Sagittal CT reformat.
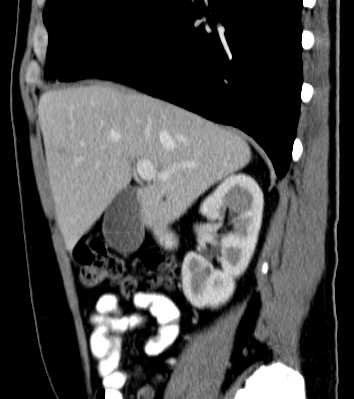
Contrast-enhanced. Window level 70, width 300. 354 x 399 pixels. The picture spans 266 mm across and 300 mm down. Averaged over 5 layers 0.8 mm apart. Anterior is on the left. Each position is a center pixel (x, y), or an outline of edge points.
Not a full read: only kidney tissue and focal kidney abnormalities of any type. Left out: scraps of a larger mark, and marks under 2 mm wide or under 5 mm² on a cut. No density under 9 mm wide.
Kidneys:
Right kidney tissue: outline (238, 173) (244, 173) (254, 179) (261, 188) (264, 197) (262, 221) (257, 236) (257, 242) (253, 250) (253, 255) (245, 271) (238, 279) (235, 285) (234, 292) (222, 306) (217, 308) (197, 307) (189, 302) (183, 291) (182, 265) (185, 256) (190, 251) (203, 254) (209, 258) (210, 262) (215, 268) (222, 271) (224, 268) (220, 257) (223, 238) (234, 230) (230, 227) (230, 224) (238, 215) (230, 211) (228, 208) (227, 208) (221, 212) (219, 219) (208, 219) (204, 215) (202, 215) (199, 209) (203, 200) (209, 197) (226, 179).
The right kidney shows no marked focal abnormality here.